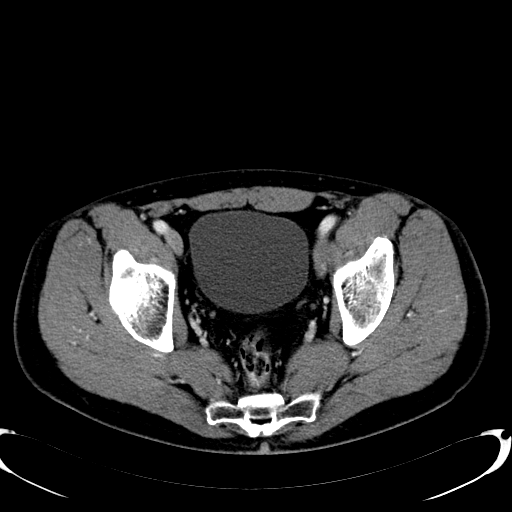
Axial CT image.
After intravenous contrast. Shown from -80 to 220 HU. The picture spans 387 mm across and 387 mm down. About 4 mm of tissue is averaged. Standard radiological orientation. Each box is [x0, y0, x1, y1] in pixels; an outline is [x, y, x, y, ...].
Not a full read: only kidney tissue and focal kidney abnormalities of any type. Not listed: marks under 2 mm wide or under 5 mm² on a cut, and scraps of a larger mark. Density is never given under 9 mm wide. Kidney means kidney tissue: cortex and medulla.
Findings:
The slice lies below the level of the kidney, by roughly 18 cm; no kidney tissue is cut.